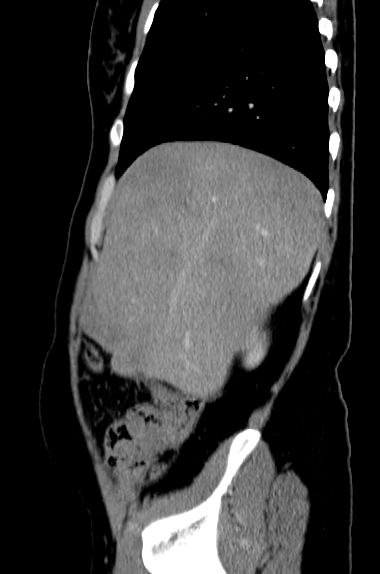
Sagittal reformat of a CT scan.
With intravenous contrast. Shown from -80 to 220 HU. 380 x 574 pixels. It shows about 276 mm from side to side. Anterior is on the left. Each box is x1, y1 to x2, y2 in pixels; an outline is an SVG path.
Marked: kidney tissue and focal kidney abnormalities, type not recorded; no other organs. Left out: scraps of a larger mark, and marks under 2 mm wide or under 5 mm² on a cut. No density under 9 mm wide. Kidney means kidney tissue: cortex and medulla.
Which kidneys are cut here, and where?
Right kidney tissue: outline M253 330H266L269 343L267 346L266 356L262 361L257 366L248 367L244 366L241 363L243 356V349L250 339Z.
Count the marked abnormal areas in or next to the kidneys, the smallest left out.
None.
No focal abnormality is marked in the right kidney on this image.